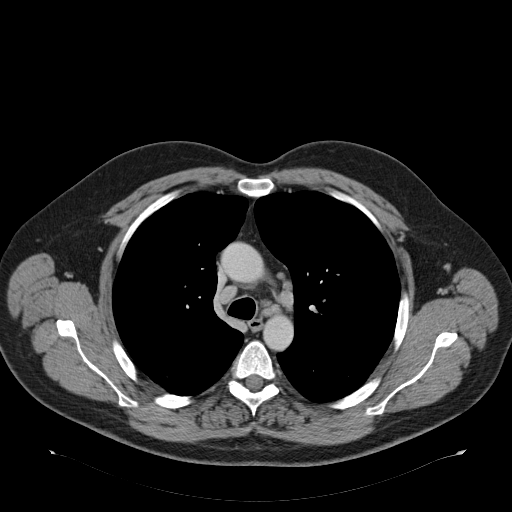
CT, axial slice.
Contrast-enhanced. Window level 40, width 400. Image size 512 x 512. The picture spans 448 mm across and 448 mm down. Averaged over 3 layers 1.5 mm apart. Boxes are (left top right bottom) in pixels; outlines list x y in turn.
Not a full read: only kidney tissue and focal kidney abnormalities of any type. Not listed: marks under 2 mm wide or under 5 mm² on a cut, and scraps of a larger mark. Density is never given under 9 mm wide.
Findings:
No kidney is on this slice, which lies roughly 20 cm above the level of the kidneys.